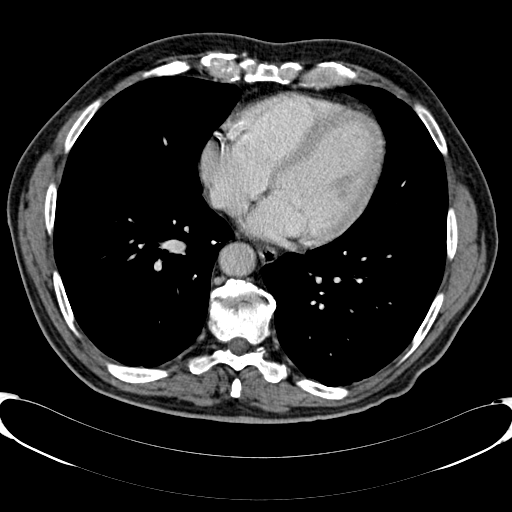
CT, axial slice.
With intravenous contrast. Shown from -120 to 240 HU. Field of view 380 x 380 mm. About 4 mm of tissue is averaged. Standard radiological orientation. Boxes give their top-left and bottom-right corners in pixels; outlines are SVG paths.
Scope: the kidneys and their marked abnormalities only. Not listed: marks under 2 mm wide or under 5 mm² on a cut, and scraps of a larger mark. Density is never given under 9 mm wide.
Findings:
No kidney is on this slice, which lies roughly 9 cm above the level of the kidneys.